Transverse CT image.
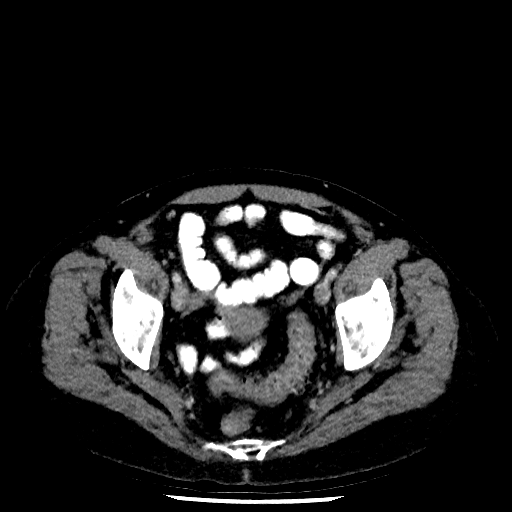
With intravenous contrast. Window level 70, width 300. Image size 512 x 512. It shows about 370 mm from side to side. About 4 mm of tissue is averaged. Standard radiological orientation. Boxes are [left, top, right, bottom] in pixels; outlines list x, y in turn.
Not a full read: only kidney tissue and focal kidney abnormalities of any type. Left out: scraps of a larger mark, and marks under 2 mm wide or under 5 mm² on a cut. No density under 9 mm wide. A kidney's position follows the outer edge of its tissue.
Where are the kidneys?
The slice lies below the level of the kidneys, by about 11 cm; no kidney tissue is cut.
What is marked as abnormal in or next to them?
None.